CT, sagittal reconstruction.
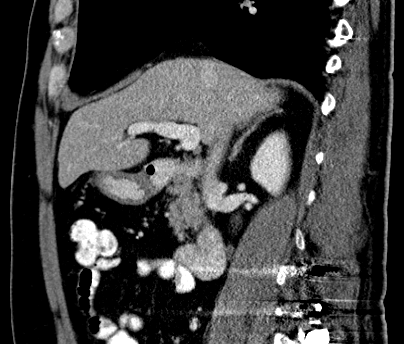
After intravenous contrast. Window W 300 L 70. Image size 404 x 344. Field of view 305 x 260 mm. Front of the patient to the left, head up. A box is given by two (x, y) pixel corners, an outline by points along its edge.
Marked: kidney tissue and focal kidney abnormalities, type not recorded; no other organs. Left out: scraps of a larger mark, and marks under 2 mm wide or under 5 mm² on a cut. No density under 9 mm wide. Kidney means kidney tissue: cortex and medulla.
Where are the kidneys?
Right kidney tissue: outline (277, 132) (287, 133) (288, 153) (290, 156) (290, 161) (289, 177) (287, 182) (279, 195) (274, 196) (253, 178) (250, 165) (253, 157) (262, 144) (272, 134).
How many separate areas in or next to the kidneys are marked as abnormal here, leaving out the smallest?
None.
The right kidney shows no marked abnormality here.